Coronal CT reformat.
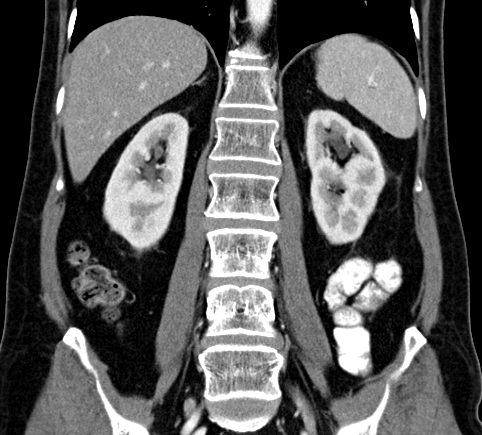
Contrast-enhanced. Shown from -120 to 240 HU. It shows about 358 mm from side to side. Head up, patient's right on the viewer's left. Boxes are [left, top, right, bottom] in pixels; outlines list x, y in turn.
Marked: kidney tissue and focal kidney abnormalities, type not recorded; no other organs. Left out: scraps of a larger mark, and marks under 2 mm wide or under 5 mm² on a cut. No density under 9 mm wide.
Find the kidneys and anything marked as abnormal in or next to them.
The right renal parenchyma is at [102, 110, 191, 253]. The left renal parenchyma is at [304, 107, 388, 246].
No focal abnormality is recorded in either kidney on this cut.